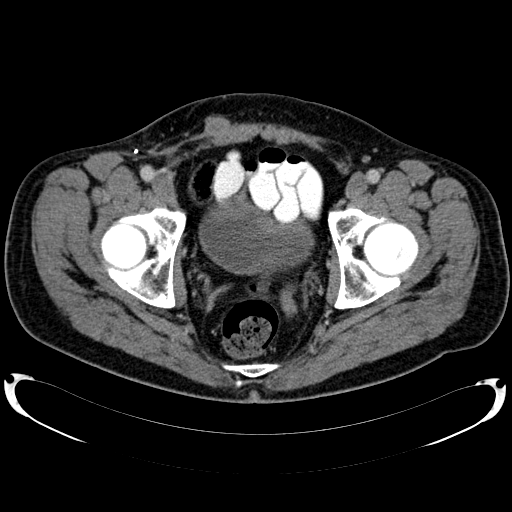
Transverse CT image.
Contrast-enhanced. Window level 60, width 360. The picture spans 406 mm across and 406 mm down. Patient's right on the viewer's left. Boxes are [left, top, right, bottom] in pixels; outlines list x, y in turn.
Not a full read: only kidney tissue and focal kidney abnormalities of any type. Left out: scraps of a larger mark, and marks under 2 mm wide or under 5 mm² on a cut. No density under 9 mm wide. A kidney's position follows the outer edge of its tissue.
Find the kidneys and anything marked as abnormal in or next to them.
No kidney is on this slice, which lies roughly 16 cm below the level of the kidneys.